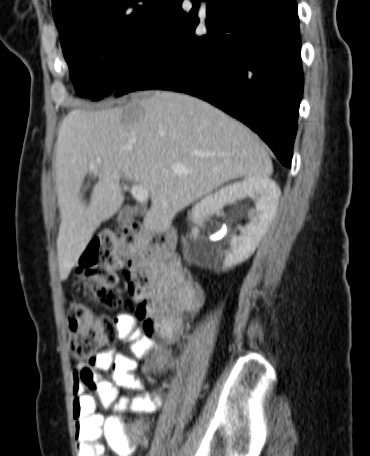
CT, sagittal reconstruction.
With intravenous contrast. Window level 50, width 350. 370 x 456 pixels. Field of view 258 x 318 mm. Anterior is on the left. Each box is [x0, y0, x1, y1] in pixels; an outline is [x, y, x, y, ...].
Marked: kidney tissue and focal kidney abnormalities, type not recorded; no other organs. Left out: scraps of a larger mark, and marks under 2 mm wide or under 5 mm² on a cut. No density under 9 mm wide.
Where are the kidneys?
Right kidney tissue: outline [252, 176, 266, 177, 277, 183, 280, 189, 280, 195, 276, 206, 276, 212, 273, 216, 271, 225, 259, 243, 258, 247, 255, 249, 255, 251, 248, 260, 234, 267, 224, 267, 223, 266, 225, 259, 225, 252, 231, 250, 230, 247, 232, 245, 230, 243, 230, 239, 241, 233, 241, 229, 248, 222, 250, 215, 255, 207, 255, 203, 250, 198, 247, 197, 235, 204, 227, 205, 223, 209, 197, 222, 192, 222, 189, 219, 189, 213, 197, 203, 204, 200, 207, 196, 211, 196, 222, 188, 227, 187, 231, 183, 236, 183, 247, 177].
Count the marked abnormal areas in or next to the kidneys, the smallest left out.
None.
The right kidney shows no marked abnormality here.